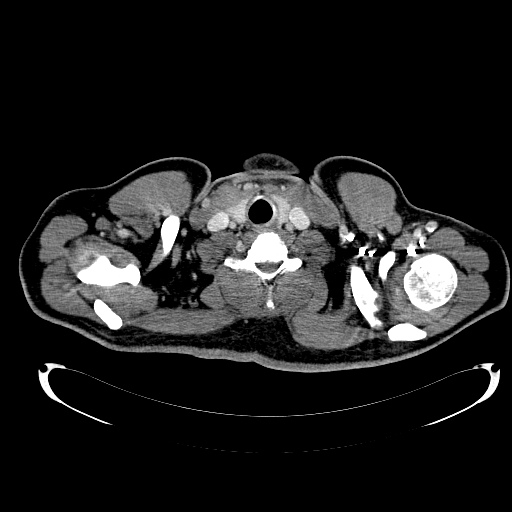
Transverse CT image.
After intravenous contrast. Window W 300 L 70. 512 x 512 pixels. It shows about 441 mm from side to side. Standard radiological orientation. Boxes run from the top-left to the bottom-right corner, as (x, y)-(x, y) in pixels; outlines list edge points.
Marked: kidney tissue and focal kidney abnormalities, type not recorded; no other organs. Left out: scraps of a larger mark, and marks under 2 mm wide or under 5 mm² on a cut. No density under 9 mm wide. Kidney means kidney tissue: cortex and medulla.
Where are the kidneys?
This slice is about 26 cm above the level of the kidneys and shows no kidney.
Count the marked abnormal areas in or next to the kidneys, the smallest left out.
None.